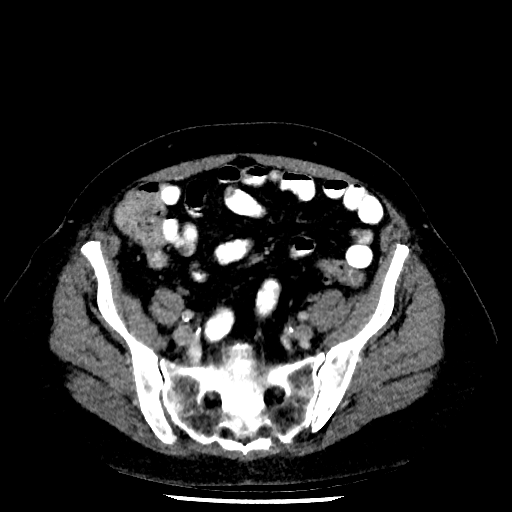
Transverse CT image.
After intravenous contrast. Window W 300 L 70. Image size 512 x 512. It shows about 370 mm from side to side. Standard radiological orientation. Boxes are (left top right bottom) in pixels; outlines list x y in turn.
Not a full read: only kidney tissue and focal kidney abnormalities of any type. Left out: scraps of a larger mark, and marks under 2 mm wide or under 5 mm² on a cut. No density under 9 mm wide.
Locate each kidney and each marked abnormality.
The slice lies below the level of the kidneys, by roughly 6 cm; no kidney tissue is cut.